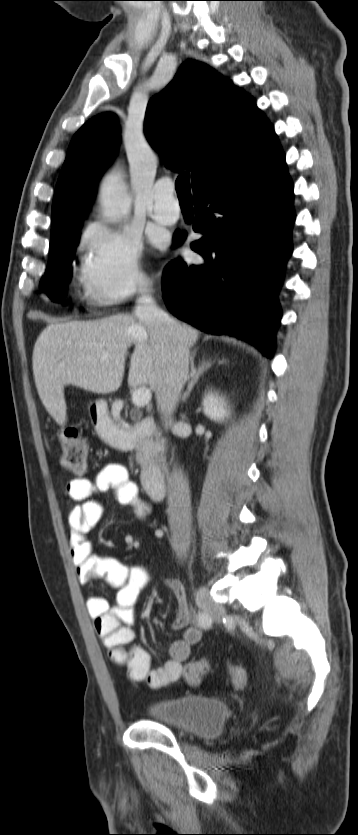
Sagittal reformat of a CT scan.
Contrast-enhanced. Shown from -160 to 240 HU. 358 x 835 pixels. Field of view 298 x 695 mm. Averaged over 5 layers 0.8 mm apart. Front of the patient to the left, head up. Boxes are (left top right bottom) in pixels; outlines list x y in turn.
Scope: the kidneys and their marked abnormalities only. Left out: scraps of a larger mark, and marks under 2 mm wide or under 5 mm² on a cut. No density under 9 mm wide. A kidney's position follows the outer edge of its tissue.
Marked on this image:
Right kidney tissue: (200 389 231 424).
No focal abnormality is marked in the right kidney on this image.